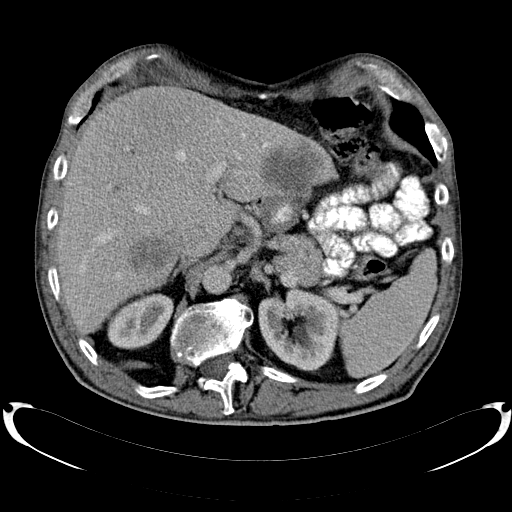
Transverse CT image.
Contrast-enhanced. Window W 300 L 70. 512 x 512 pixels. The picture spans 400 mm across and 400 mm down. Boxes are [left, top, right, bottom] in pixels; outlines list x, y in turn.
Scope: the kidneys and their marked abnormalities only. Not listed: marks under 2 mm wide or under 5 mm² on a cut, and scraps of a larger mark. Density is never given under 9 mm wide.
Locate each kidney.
Right kidney tissue: [107, 292, 175, 350], cut through its upper pole. Left kidney tissue: [257, 287, 340, 372].
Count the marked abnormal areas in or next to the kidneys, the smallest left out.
None.
No focal abnormality is recorded in either kidney on this cut.